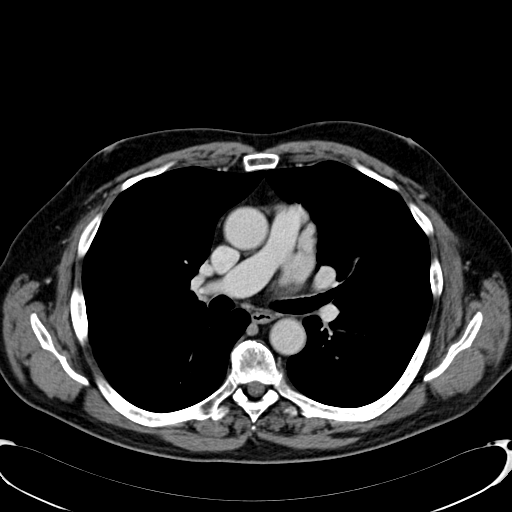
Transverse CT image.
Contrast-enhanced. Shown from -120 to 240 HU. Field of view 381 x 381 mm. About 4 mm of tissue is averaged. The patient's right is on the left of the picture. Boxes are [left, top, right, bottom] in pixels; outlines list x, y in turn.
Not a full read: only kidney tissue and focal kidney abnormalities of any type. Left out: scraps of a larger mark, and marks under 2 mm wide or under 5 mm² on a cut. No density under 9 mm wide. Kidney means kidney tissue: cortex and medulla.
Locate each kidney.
The slice lies above the level of the kidneys, by roughly 18 cm; no kidney tissue is cut.
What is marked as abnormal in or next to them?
None.